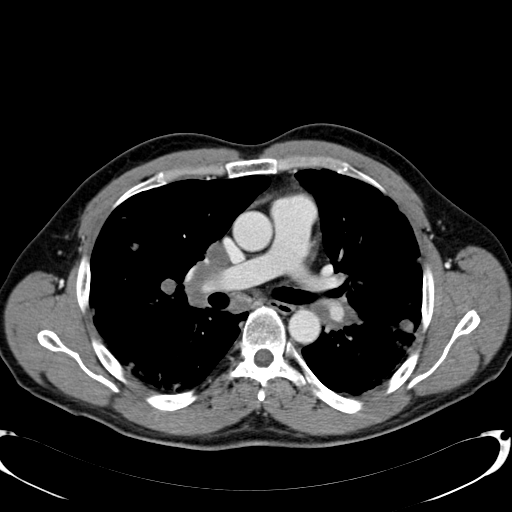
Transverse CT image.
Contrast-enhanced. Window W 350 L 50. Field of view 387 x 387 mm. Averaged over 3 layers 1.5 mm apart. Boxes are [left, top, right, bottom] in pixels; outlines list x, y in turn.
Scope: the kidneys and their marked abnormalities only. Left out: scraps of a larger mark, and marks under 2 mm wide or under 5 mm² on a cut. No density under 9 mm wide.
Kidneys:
This slice is roughly 14 cm above the level of the kidney and shows no kidney.